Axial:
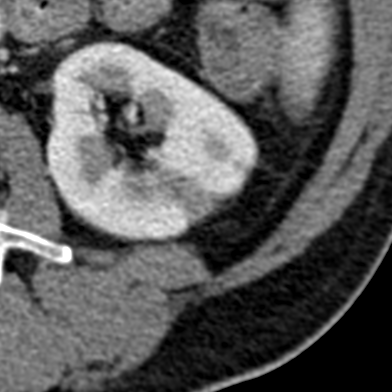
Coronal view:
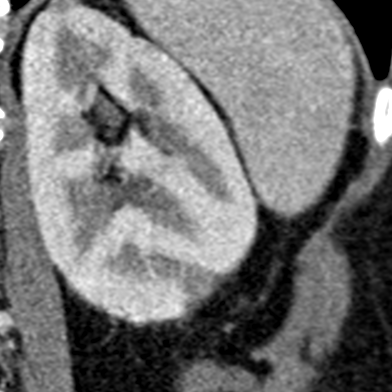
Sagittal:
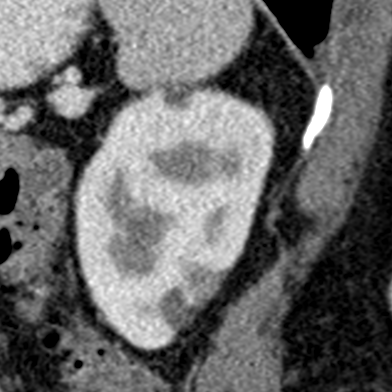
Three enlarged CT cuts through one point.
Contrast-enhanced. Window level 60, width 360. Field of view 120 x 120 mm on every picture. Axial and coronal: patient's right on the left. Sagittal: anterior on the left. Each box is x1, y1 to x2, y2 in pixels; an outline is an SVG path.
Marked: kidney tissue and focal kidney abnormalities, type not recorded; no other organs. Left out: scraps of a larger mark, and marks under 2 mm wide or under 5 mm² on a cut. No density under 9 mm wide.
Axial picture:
Left kidney tissue: outline M107 42H117L121 47L136 49L150 59L157 61L165 69L178 72L185 79L198 84L212 98L221 102L226 110L233 113L253 137L256 154L255 163L240 191L227 197L218 206L215 195L210 189L198 186L191 188L186 192L185 207L188 215L195 223L179 236L168 239L129 238L109 233L106 229L89 223L85 217L78 215L66 203L58 191L53 173L49 170L48 144L49 135L54 129L52 120L54 113L55 74L79 50L105 46Z, at the level of its lower pole.
11 by 10 mm abnormality of the left kidney, posterolateral part, at x1=183 y1=184 x2=218 y2=222; mean about 70 HU, lower than the kidney tissue beside it (about 145 HU).
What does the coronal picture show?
Left kidney tissue: outline M65 0H82L94 7L118 22L132 35L156 46L182 68L201 94L207 99L211 108L222 122L226 133L230 137L235 155L241 164L243 176L250 187L255 203V230L251 247L242 261L220 283L216 282V277L208 272L184 273L183 275L186 279L180 290L182 292L204 293L205 298L185 315L168 322L154 324L129 323L107 315L90 300L75 292L65 276L57 268L39 229L34 202L31 164L27 150L26 106L23 85L25 48L34 21L39 13L48 6L63 11L68 5Z.
Abnormality of the left kidney, at x1=51 y1=0 x2=70 y2=14; partly outside the picture. 12 by 8 mm abnormality of the left kidney, lateral lower pole, at x1=177 y1=269 x2=219 y2=295.
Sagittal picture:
Left kidney tissue: outline M202 90L222 92L265 113L274 130V149L261 189L253 226L248 234L245 248L234 268L226 274L218 272H195L188 275L186 278L188 280L187 288L189 290L208 293L201 311L198 314L194 313L179 290L175 289L170 291L161 303V309L165 319L172 325L180 326L181 330L163 348L141 349L124 339L104 319L91 295L81 268L75 225V198L85 168L98 152L105 135L115 119L129 105L137 99L154 97L160 92H165L166 103L169 107L175 109L184 106L190 94Z.
The left kidney has an abnormality of 11 by 10 mm, posterior lower pole, at x1=159 y1=287 x2=196 y2=328. The left kidney has an abnormality of 8 by 6 mm, at x1=163 y1=89 x2=191 y2=111. The left kidney has an abnormality of 12 by 8 mm, posterior lower pole, at x1=183 y1=269 x2=225 y2=295.
Axial x1=183 y1=184 x2=218 y2=222, coronal x1=177 y1=269 x2=219 y2=295 and sagittal x1=183 y1=269 x2=225 y2=295 show the same abnormality: left kidney, posterolateral lower pole, 12 x 12 x 7 mm (transverse x AP x craniocaudal).